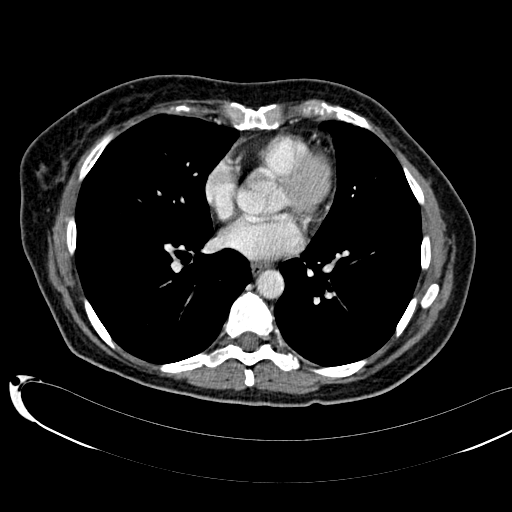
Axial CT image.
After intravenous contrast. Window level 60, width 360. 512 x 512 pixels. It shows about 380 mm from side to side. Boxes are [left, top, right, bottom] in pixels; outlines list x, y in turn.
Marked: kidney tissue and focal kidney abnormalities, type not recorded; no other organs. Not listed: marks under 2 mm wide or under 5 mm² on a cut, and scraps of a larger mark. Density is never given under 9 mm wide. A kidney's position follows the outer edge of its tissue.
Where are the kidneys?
No kidney is on this slice, which lies roughly 10 cm above the level of the kidneys.
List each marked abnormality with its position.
None.